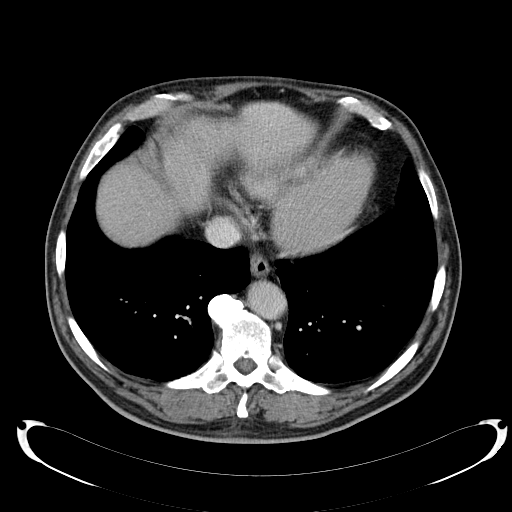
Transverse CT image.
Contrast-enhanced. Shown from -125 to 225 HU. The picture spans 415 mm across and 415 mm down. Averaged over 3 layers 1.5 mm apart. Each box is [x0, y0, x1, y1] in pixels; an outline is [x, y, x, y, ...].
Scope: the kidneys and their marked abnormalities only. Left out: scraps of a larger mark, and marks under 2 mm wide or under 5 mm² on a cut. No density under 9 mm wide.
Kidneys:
The slice lies above the level of the kidneys, by about 8 cm; no kidney tissue is cut.